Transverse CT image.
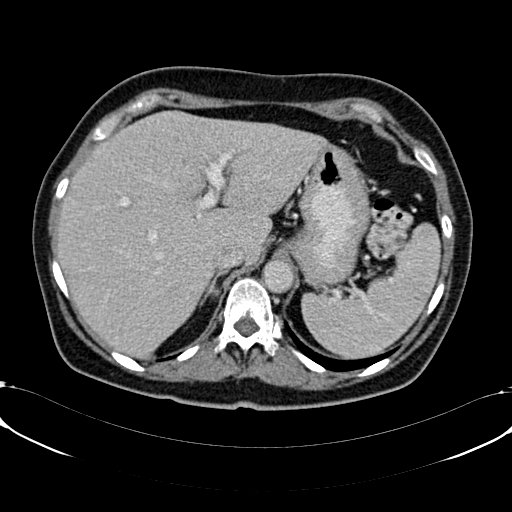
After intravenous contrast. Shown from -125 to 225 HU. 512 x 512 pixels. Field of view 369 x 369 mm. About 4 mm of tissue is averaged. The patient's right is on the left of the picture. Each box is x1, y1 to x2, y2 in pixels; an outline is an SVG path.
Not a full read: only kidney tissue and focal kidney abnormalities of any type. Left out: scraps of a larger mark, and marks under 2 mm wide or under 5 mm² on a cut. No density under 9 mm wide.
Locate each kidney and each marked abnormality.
This slice is less than 3 cm above the level of the kidneys and shows no kidney.